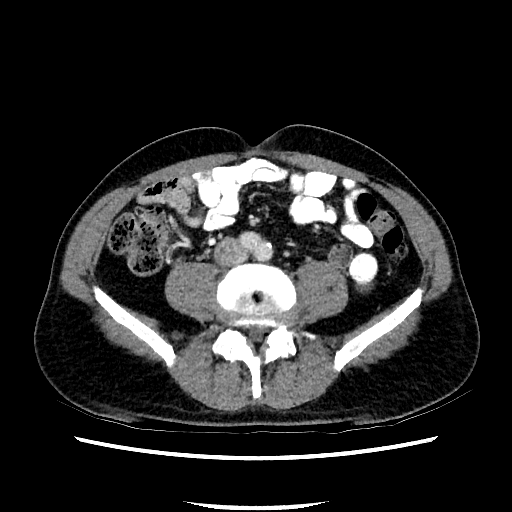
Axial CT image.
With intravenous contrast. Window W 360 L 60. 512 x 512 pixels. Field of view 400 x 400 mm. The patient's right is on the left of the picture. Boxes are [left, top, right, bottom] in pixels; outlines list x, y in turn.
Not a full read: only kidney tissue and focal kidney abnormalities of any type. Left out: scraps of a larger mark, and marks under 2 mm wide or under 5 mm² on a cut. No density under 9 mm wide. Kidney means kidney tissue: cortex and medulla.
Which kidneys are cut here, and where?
The slice lies below the level of the kidneys, by roughly 5 cm; no kidney tissue is cut.
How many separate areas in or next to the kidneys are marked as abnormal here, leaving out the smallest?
None.